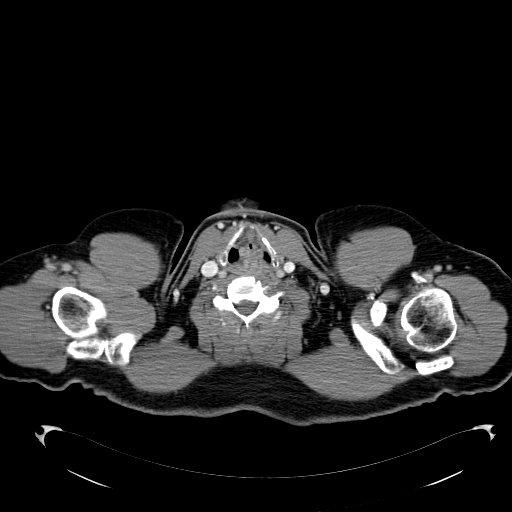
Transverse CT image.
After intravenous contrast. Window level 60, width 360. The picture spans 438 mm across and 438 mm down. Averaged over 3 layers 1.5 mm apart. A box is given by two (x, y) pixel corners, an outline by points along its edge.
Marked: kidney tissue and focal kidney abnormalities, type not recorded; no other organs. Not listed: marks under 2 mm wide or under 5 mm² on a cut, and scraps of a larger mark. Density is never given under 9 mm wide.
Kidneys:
The slice lies above the level of the kidneys, by about 31 cm; no kidney tissue is cut.